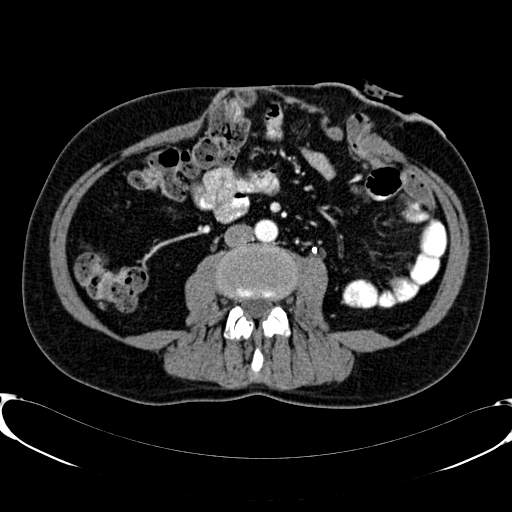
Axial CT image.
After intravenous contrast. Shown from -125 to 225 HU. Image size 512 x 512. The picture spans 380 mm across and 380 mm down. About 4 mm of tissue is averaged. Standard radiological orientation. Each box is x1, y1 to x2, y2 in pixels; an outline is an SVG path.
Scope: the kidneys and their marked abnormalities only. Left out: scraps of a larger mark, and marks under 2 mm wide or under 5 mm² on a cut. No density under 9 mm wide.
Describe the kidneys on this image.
No kidney is on this slice, which lies less than 3 cm below the level of the kidneys.